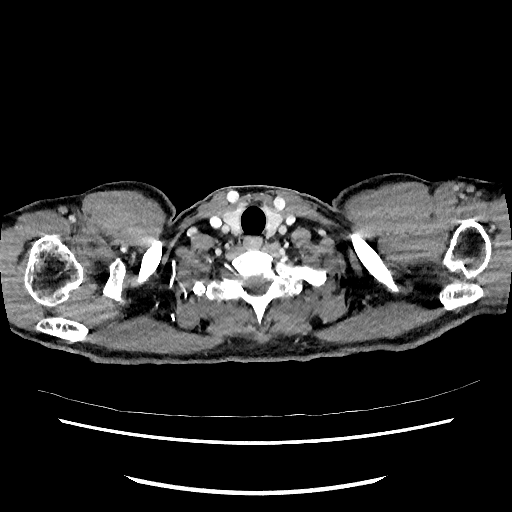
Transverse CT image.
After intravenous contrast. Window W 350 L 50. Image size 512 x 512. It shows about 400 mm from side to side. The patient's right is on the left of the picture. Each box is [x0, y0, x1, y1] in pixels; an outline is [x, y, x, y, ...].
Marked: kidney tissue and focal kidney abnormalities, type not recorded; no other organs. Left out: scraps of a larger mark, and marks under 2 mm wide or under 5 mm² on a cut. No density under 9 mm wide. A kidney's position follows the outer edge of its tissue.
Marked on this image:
The slice lies above the level of the kidneys, by about 30 cm; no kidney tissue is cut.